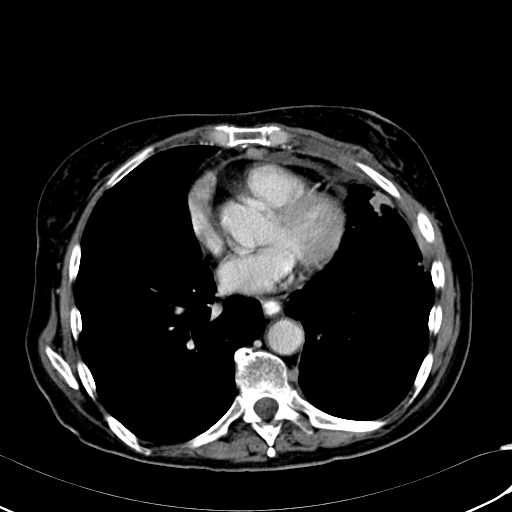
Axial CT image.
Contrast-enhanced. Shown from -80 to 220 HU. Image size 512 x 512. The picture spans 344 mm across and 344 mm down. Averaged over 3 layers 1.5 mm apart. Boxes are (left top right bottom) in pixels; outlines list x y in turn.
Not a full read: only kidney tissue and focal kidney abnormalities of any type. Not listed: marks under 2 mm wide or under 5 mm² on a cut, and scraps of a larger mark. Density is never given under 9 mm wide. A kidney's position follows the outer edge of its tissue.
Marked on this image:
This slice is about 9 cm above the level of the kidneys and shows no kidney.